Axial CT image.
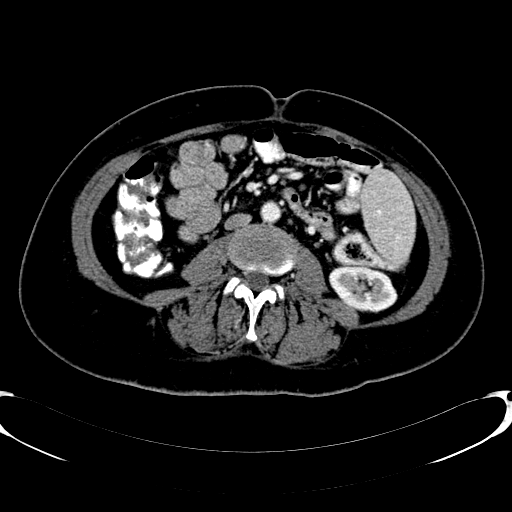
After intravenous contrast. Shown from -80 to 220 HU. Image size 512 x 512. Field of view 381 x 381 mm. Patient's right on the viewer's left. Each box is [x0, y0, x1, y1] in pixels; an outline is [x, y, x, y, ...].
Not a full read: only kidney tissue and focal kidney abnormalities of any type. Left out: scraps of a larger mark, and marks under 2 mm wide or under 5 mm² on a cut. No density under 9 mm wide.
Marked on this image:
No right kidney on this image. Left kidney tissue: outline [342, 267, 368, 268, 386, 275, 397, 293, 397, 300, 395, 303, 385, 310, 379, 312, 363, 311, 346, 303, 340, 299, 330, 284, 331, 273, 337, 268]; the slice crosses its lower pole.
No focal abnormality is marked in the left kidney on this image.